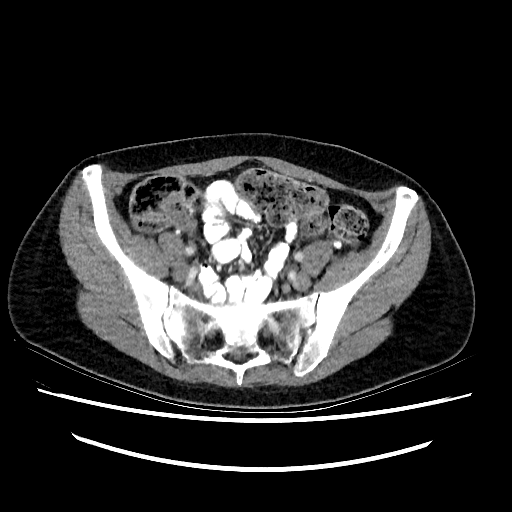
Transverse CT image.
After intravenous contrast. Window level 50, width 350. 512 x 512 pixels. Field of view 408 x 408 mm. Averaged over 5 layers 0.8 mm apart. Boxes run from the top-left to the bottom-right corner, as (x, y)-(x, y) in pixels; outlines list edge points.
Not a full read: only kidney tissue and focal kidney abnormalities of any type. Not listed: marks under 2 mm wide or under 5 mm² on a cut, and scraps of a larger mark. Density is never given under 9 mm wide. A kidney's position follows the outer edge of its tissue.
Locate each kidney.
This slice is roughly 10 cm below the level of the kidneys and shows no kidney.
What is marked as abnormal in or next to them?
None.